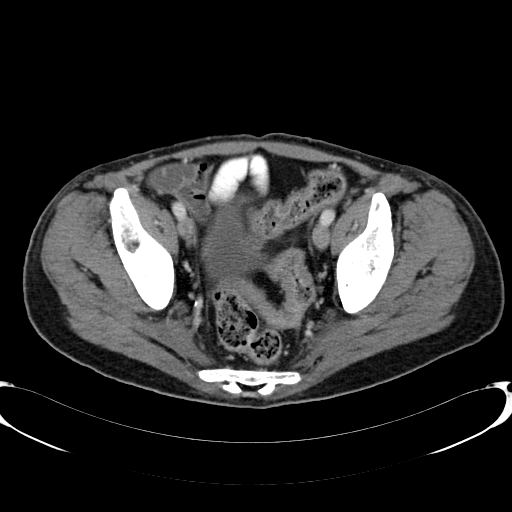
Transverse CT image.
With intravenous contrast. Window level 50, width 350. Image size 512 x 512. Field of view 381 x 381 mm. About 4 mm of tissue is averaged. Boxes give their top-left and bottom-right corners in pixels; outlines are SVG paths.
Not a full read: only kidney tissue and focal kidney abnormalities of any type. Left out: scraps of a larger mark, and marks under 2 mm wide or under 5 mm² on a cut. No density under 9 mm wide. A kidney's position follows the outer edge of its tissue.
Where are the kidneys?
No kidney is on this slice, which lies roughly 15 cm below the level of the kidneys.
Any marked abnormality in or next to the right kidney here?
No.
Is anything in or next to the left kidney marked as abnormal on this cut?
No.